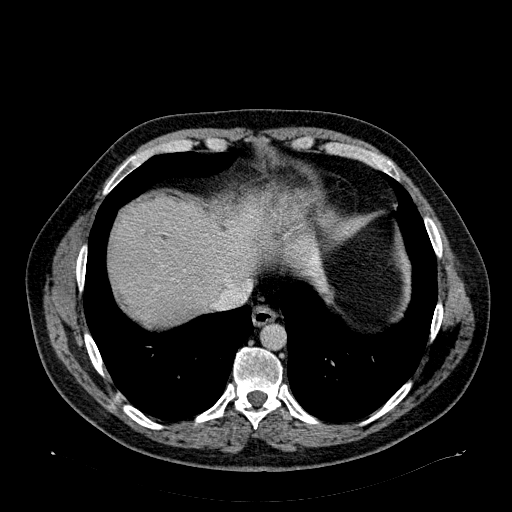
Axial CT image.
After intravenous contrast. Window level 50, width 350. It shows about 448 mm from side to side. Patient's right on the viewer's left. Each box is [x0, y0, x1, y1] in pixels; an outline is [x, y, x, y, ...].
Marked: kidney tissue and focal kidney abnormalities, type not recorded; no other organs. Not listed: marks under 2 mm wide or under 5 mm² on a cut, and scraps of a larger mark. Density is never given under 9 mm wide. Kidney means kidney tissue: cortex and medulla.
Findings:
This slice is roughly 7 cm above the level of the kidneys and shows no kidney.